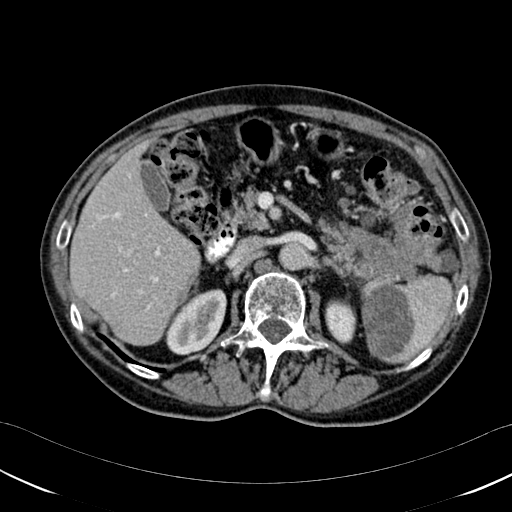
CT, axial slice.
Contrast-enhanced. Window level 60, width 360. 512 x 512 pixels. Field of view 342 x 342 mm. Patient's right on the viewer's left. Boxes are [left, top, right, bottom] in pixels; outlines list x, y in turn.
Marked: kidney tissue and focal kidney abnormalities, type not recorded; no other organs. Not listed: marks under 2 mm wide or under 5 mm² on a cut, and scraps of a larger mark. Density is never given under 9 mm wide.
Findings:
Right kidney tissue: outline [211, 290, 220, 290, 221, 292, 225, 293, 226, 296, 225, 317, 223, 318, 222, 326, 220, 327, 219, 332, 217, 333, 216, 337, 211, 341, 211, 343, 209, 343, 204, 349, 199, 350, 198, 352, 190, 353, 189, 355, 177, 355, 176, 353, 172, 352, 171, 348, 168, 346, 168, 331, 171, 327, 172, 322, 174, 321, 177, 314, 180, 312, 181, 308, 187, 302, 191, 301, 196, 296, 201, 295, 202, 293, 210, 292], cut through its upper pole. Left kidney tissue: outline [332, 302, 341, 303, 350, 310, 355, 316, 356, 323, 353, 336, 350, 341, 347, 343, 341, 343, 334, 336, 330, 328, 328, 316, 326, 322, 326, 310]; the slice crosses its upper pole.
No focal abnormality is marked in either kidney on this image.